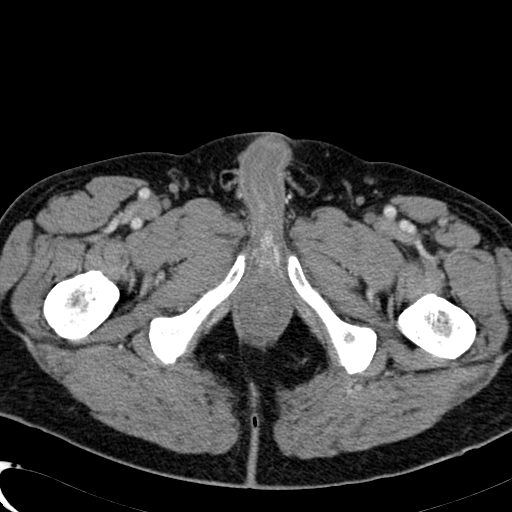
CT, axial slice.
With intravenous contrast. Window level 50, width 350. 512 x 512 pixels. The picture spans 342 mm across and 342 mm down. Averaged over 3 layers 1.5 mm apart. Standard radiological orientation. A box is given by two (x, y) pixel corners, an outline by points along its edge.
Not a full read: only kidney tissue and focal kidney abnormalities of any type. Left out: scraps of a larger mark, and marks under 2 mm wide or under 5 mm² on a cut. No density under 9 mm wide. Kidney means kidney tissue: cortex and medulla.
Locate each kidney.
This slice is about 20 cm below the level of the kidneys and shows no kidney.
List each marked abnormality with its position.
None.